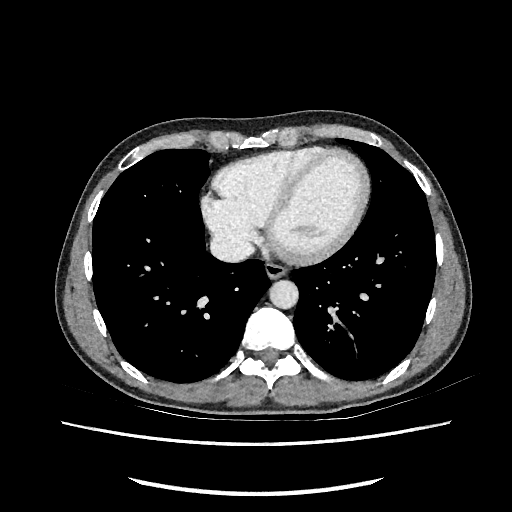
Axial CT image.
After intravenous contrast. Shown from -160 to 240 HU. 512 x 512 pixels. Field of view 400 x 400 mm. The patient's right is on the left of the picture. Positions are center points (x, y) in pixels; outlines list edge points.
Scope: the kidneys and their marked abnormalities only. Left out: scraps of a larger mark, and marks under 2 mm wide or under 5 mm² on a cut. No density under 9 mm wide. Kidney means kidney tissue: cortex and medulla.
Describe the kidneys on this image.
This slice is about 9 cm above the level of the kidneys and shows no kidney.